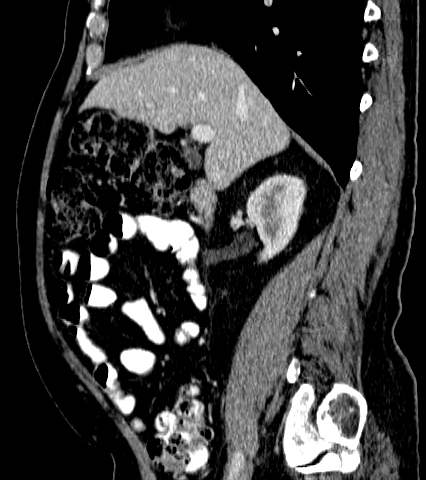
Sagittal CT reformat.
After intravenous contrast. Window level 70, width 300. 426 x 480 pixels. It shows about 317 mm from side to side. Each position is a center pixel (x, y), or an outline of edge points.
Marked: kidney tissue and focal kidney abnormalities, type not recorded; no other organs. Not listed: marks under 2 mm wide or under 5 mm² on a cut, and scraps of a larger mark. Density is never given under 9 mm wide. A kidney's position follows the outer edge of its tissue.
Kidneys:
Right kidney tissue: outline (275, 173) (287, 173) (293, 177) (299, 177) (304, 182) (305, 185) (305, 200) (303, 211) (297, 223) (296, 230) (293, 233) (293, 236) (288, 244) (280, 252) (277, 252) (272, 256) (266, 256) (265, 247) (258, 235) (258, 231) (248, 218) (248, 202) (250, 196) (256, 190) (257, 187) (267, 179) (272, 177).
No focal abnormality is marked in the right kidney on this image.